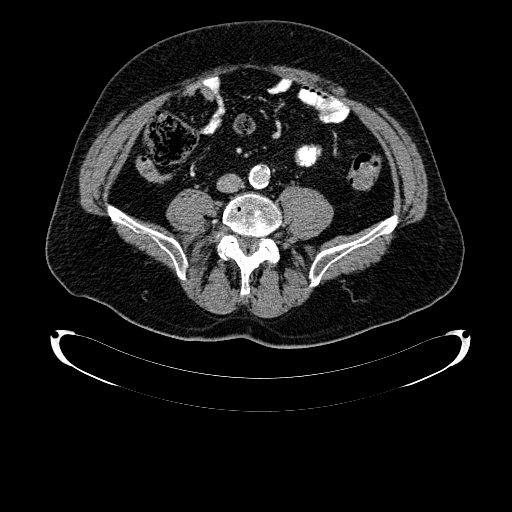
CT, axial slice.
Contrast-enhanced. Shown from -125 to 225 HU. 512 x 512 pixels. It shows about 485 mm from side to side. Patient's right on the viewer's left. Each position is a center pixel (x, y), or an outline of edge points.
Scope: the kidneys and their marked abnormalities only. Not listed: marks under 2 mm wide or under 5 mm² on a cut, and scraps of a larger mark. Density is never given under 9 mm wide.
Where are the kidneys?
No kidney is on this slice, which lies less than 3 cm below the level of the kidneys.
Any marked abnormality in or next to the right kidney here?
No.
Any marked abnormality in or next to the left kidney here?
No.